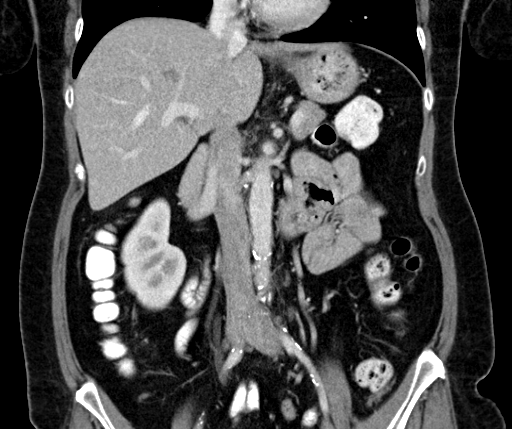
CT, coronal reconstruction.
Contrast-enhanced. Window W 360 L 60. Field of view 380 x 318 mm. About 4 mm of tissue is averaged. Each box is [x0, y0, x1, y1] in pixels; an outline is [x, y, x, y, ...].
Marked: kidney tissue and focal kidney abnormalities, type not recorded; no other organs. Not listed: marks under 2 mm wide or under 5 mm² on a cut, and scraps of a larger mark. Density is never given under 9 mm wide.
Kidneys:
Right kidney tissue: outline [159, 199, 166, 201, 171, 211, 169, 242, 172, 245, 178, 247, 183, 252, 188, 262, 184, 281, 172, 299, 171, 303, 165, 309, 155, 311, 142, 304, 127, 287, 127, 283, 125, 281, 125, 271, 120, 261, 120, 257, 123, 249, 123, 242, 133, 226, 144, 211, 154, 201]. No left kidney on this image.
No focal abnormality is marked in the right kidney on this image.